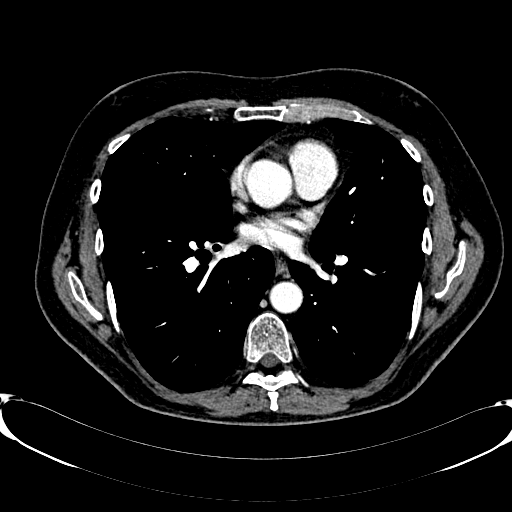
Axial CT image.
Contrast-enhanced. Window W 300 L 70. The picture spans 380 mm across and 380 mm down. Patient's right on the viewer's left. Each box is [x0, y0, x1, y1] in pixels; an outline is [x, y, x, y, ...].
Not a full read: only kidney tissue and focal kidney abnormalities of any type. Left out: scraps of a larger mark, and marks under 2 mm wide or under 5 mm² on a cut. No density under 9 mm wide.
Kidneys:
No kidney is on this slice, which lies roughly 16 cm above the level of the kidneys.